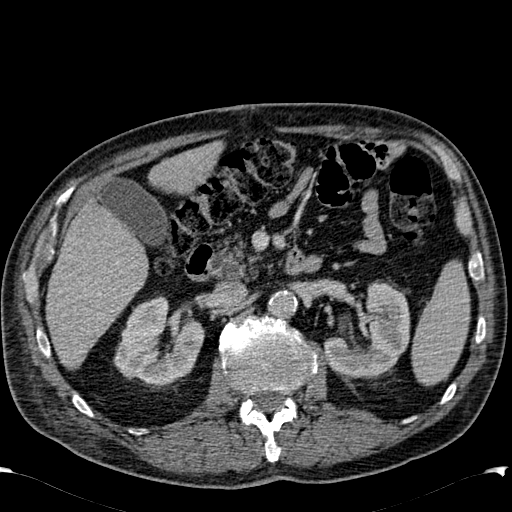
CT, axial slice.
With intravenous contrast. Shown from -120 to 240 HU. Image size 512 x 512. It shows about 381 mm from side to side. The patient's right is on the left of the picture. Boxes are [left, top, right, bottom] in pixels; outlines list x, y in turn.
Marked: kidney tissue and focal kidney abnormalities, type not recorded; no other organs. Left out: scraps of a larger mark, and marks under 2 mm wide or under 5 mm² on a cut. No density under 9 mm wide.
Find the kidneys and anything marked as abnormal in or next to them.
The right renal parenchyma is at [111, 295, 206, 389]. Left kidney [322, 280, 413, 379], at the level of its interpolar region.
Abnormality of the left kidney, at [322, 335, 328, 341]; only its edge is cut here.
The right kidney shows no marked abnormality here.